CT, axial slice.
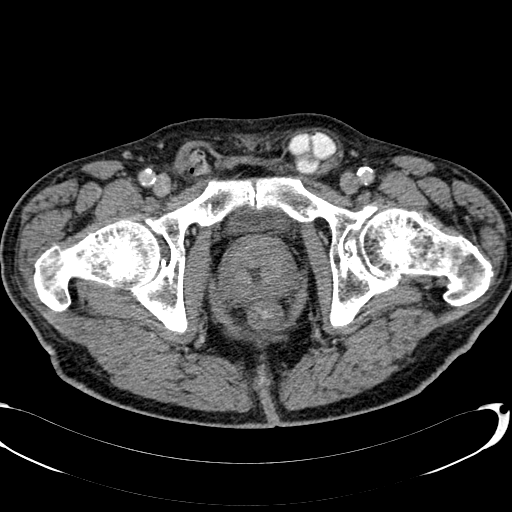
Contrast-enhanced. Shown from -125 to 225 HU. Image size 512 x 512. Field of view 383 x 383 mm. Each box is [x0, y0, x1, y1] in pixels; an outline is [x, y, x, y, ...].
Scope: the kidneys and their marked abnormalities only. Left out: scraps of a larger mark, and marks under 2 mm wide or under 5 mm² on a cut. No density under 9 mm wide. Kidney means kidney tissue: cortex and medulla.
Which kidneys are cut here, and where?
The slice lies below the level of the kidneys, by about 12 cm; no kidney tissue is cut.
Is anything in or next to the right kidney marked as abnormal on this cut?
No.
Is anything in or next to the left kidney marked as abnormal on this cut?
No.